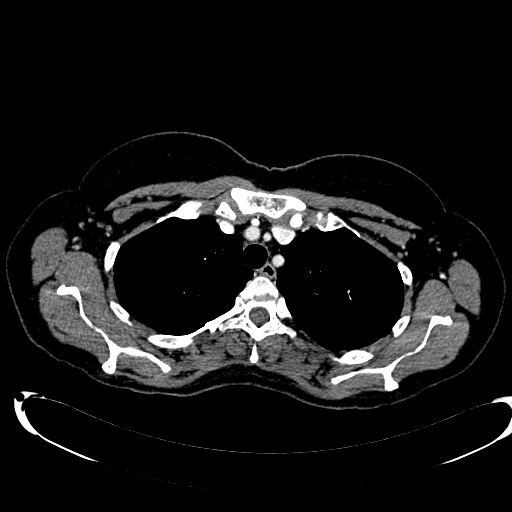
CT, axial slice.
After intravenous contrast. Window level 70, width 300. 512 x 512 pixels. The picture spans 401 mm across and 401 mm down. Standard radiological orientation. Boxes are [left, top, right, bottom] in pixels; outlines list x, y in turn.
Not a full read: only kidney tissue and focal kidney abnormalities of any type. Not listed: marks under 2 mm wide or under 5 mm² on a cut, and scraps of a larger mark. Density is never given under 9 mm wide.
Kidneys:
This slice is roughly 23 cm above the level of the kidneys and shows no kidney.